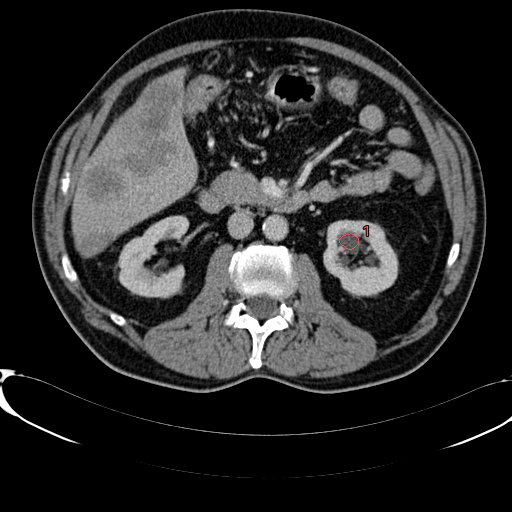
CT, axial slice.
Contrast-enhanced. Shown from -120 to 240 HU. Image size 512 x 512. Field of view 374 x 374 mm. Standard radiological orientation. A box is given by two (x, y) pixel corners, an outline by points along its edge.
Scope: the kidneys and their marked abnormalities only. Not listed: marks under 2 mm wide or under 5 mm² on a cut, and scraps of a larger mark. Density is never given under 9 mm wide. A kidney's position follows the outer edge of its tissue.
Right kidney tissue: outline (176, 215) (183, 216) (188, 219) (188, 231) (181, 240) (177, 240) (176, 238) (169, 238) (168, 240) (158, 242) (155, 246) (155, 253) (153, 253) (151, 257) (149, 257) (144, 262) (144, 267) (146, 270) (152, 272) (157, 277) (159, 277) (164, 272) (167, 272) (172, 268) (182, 266) (183, 278) (181, 292) (175, 294) (172, 297) (167, 298) (145, 297) (141, 296) (140, 294) (131, 292) (129, 289) (122, 285) (119, 279) (120, 253) (131, 240) (137, 237) (141, 237) (149, 227) (155, 225) (160, 220). Left kidney tissue: outline (338, 220) (366, 220) (367, 222) (374, 223) (385, 233) (386, 239) (392, 245) (398, 257) (398, 277) (392, 286) (388, 287) (383, 292) (376, 294) (375, 296) (353, 296) (352, 294) (346, 292) (344, 288) (341, 286) (340, 280) (334, 277) (327, 270) (324, 266) (324, 252) (327, 248) (327, 230) (329, 229) (331, 223) (337, 222).
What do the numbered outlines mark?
1. Marked area at the sinus of the left kidney, lesion or part of the collecting system, not told apart; attenuation near 15 HU, close to water in density, darker than the nearby kidney tissue (about 115 HU).